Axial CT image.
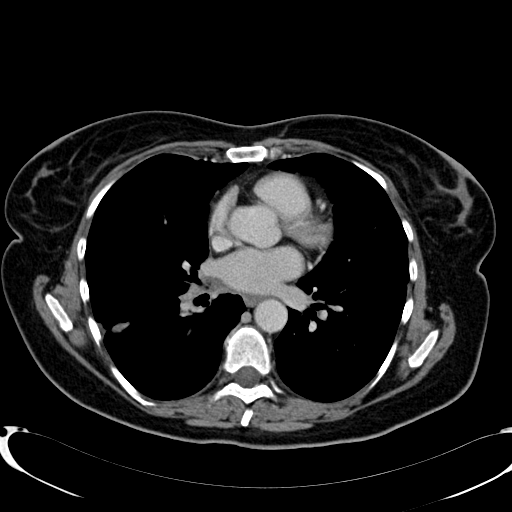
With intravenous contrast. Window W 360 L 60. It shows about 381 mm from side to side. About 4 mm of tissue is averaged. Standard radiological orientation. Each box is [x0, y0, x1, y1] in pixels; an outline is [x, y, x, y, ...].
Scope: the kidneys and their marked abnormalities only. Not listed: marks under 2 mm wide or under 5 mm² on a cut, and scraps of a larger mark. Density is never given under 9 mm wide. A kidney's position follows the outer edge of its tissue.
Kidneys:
The slice lies above the level of the kidneys, by about 12 cm; no kidney tissue is cut.